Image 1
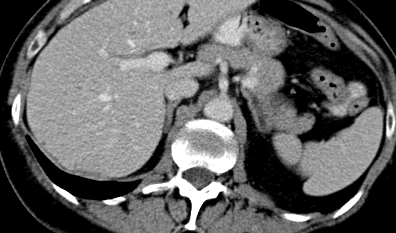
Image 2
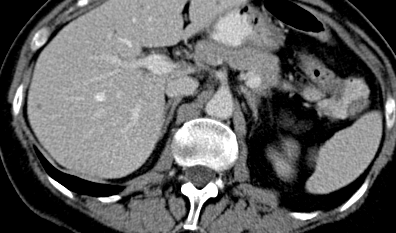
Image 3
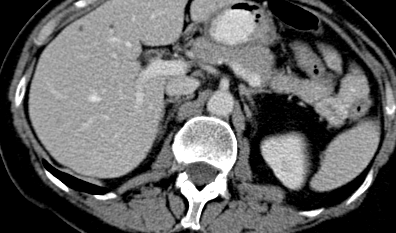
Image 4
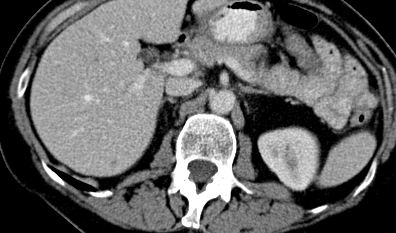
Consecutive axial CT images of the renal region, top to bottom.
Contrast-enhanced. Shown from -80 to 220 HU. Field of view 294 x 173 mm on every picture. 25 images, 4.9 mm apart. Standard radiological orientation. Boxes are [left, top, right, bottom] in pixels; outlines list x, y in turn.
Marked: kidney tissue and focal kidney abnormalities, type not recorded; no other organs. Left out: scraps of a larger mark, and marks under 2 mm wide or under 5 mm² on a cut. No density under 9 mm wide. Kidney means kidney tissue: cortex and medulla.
The left kidney comes into view on image 2. On image 2, left kidney [266, 146, 298, 181]. No lesion is marked on images 1 to 4.
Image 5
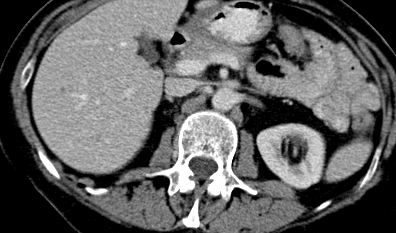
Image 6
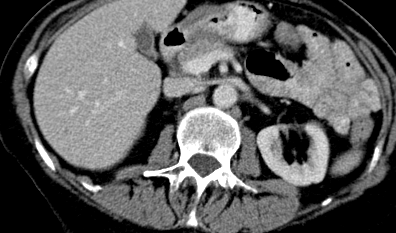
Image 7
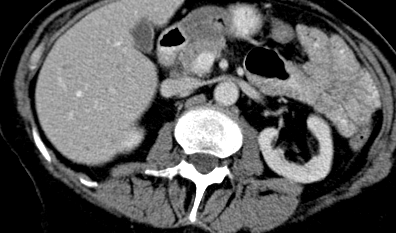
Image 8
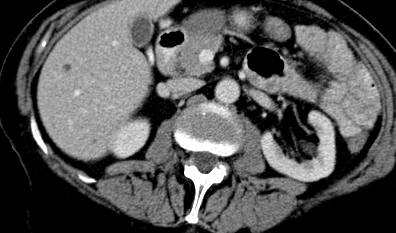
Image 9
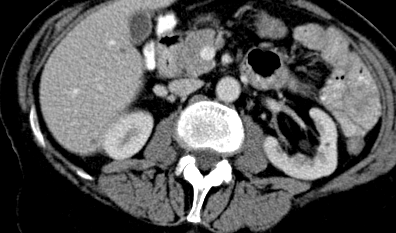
Right kidney: first seen on image 7. On image 5, left kidney [255, 122, 326, 191]. Images 5 to 9: no lesion recorded.
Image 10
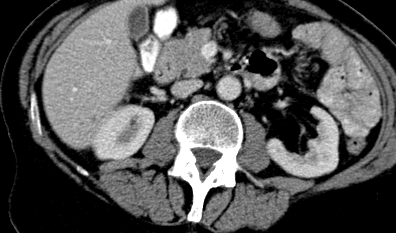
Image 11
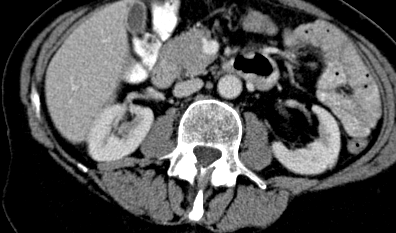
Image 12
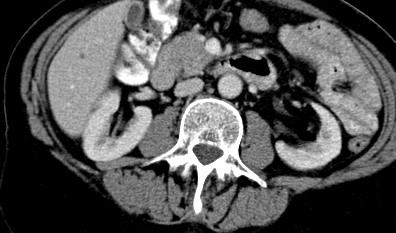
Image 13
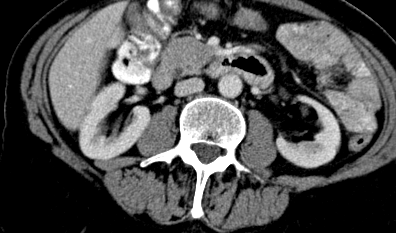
On image 11, right kidney [86, 100, 155, 164] and left kidney [270, 103, 342, 176]. Images 10 to 13: no lesion recorded.
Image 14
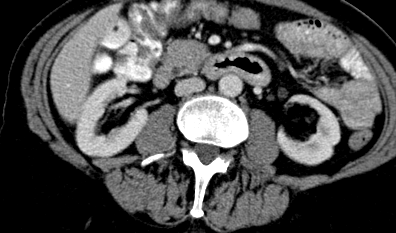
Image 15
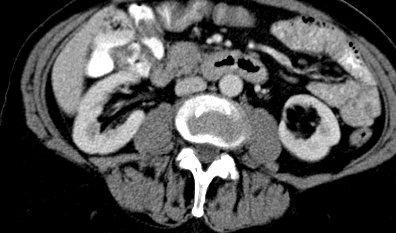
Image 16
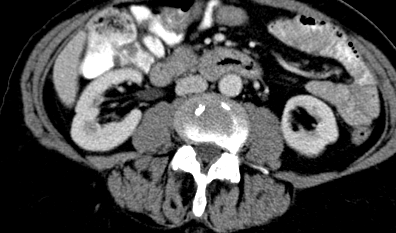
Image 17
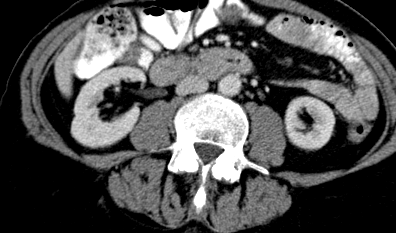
On image 15, right kidney [72, 71, 147, 156] and left kidney [278, 93, 342, 163]. No lesion is marked on images 14 to 17.
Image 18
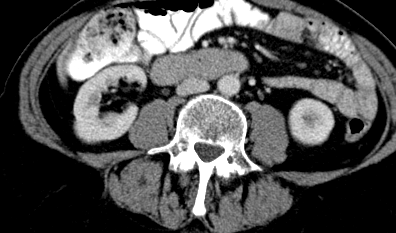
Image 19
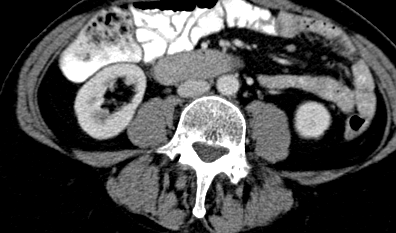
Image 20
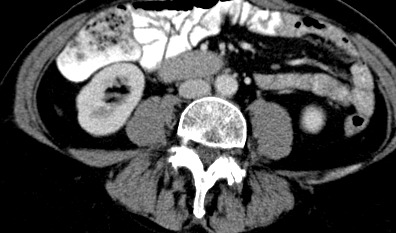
On image 18, right kidney [72, 64, 148, 143] and left kidney [287, 96, 336, 146]. No lesion is marked on images 18 to 20. Left kidney: last seen on image 20.
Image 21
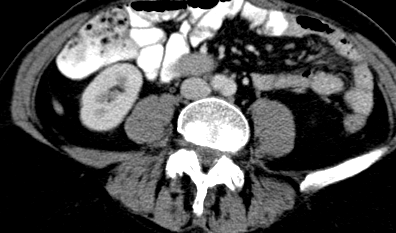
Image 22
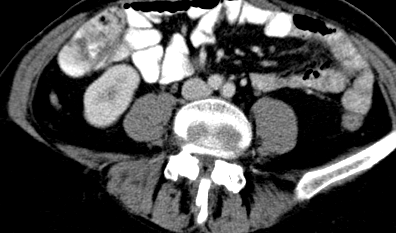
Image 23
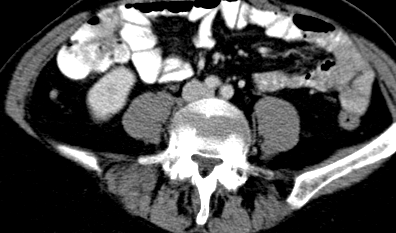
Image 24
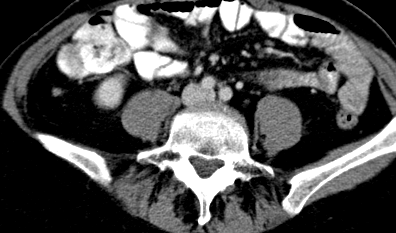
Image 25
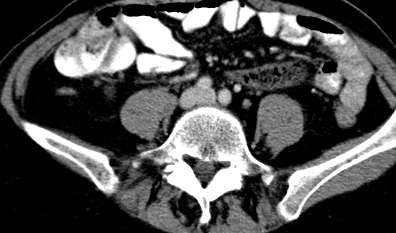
On image 23, right kidney [86, 65, 136, 121]. Images 21 to 25: no lesion recorded. Right kidney: last seen on image 24.
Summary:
The right kidney measures about 10 cm from pole to pole (tissue volume about 110 mL), with no marked lesions.
The left kidney measures about 10.5 cm from pole to pole (tissue volume about 100 mL), with no marked lesions.